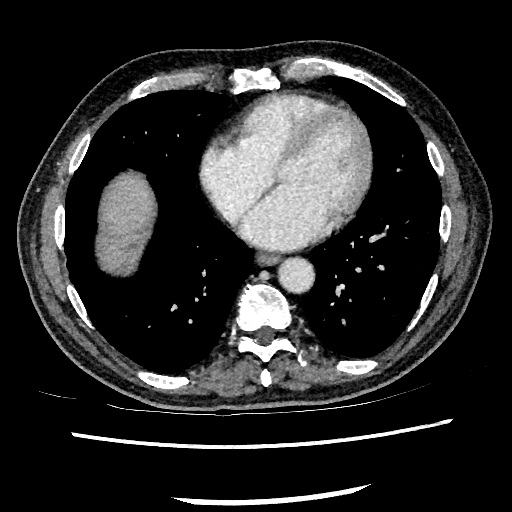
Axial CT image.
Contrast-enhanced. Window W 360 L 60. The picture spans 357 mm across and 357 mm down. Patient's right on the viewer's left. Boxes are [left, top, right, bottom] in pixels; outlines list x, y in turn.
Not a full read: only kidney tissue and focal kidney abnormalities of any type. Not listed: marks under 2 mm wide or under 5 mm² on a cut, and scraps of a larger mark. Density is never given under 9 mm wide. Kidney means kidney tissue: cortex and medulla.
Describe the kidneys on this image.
No kidney is on this slice, which lies roughly 8 cm above the level of the kidneys.